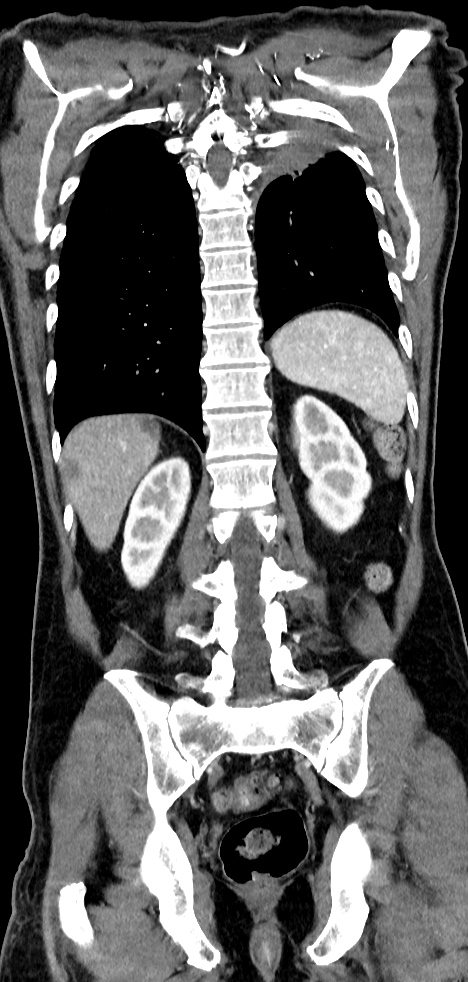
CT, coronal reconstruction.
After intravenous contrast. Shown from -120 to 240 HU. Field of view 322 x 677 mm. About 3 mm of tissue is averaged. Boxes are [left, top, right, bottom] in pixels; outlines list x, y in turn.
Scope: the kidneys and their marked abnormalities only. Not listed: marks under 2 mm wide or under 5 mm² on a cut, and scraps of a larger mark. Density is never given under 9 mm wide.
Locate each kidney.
Right kidney tissue: outline [173, 457, 180, 457, 183, 459, 188, 465, 189, 469, 191, 486, 188, 499, 186, 502, 185, 511, 181, 522, 167, 546, 163, 558, 157, 567, 152, 579, 146, 586, 135, 587, 129, 581, 123, 570, 121, 563, 121, 553, 124, 545, 124, 529, 130, 510, 130, 504, 134, 497, 137, 487, 146, 474, 154, 466, 163, 460]. Left kidney tissue: outline [302, 395, 312, 395, 317, 397, 323, 402, 325, 402, 343, 420, 350, 434, 361, 448, 366, 459, 366, 470, 371, 479, 371, 489, 363, 502, 363, 511, 357, 522, 341, 533, 331, 529, 317, 515, 312, 507, 309, 495, 311, 483, 302, 470, 299, 463, 298, 452, 294, 440, 294, 407, 299, 397].
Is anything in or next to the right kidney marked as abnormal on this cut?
No. No focal abnormality is marked in the right kidney on this image.
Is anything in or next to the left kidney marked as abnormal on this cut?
No. No focal abnormality is recorded in the left kidney on this cut.